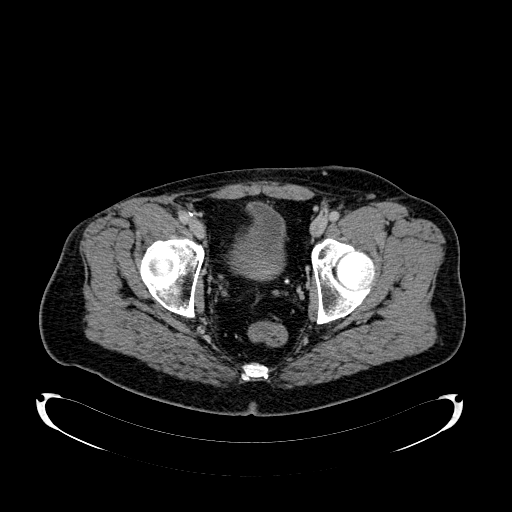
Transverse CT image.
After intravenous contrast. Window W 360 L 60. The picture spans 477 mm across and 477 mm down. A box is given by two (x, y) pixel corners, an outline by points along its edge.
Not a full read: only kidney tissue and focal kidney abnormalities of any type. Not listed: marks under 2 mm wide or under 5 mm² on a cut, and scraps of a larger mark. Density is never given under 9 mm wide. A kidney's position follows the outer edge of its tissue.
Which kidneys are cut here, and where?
This slice is about 18 cm below the level of the kidneys and shows no kidney.
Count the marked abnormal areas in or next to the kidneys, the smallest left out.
None.